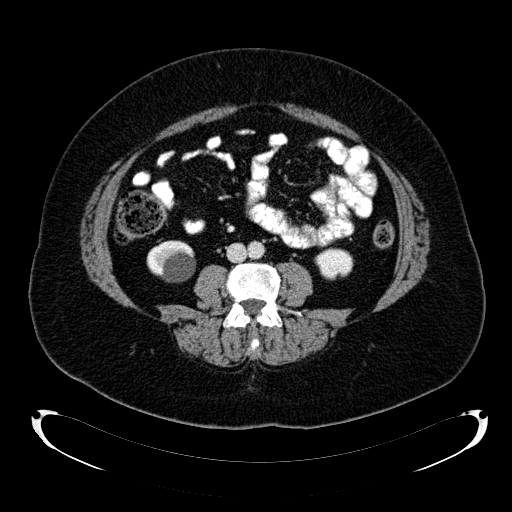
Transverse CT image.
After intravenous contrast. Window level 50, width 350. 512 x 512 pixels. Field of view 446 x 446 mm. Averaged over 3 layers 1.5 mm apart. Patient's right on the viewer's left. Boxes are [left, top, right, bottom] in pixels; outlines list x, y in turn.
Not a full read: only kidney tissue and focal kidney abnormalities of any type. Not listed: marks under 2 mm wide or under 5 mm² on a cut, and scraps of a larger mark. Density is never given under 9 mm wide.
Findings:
Right kidney tissue: outline [166, 241, 184, 242, 186, 245, 192, 249, 193, 256, 190, 256, 182, 251, 180, 251, 176, 254, 172, 255, 164, 262, 163, 265, 163, 273, 164, 276, 162, 276, 155, 273, 150, 268, 148, 265, 148, 255, 150, 251, 155, 247, 161, 245, 162, 243]; the slice crosses its lower pole. The left renal parenchyma is at [314, 247, 356, 281]; the slice crosses its lower pole.
- 30 mm focal lesion of the right kidney, posteromedial part, at [162, 250, 197, 284]; mean about 10 HU, close to water in density, darker than the nearby kidney tissue (about 145 HU).
No focal lesion is recorded in the left kidney on this cut.